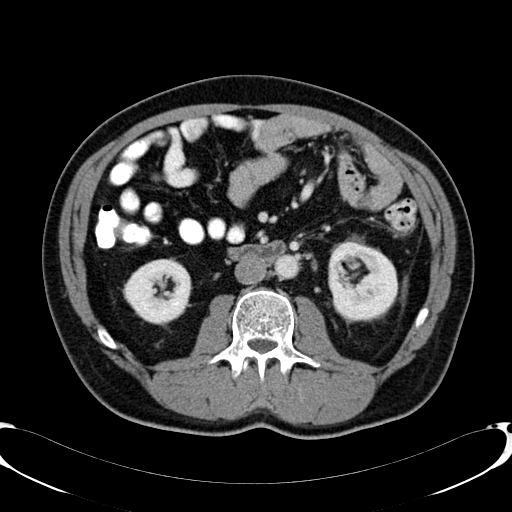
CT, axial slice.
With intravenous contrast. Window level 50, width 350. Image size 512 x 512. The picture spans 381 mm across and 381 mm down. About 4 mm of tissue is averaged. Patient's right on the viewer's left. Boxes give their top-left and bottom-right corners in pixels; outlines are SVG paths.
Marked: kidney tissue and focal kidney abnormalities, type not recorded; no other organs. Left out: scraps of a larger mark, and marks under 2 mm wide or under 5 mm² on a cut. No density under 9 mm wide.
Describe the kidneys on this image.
Right kidney tissue: outline M160 259H172L179 263L187 271L191 280V290L189 293L187 305L185 306L183 313L179 317L174 318L167 324H155L140 316L134 309L132 303L129 301L128 295L126 294V284L128 283L132 275L146 263Z; the slice crosses its lower pole. Left kidney tissue: outline M345 242L367 246L379 251L391 262L396 271L398 287L395 298L390 307L378 317L361 321H354L352 319L344 317L336 309L333 303V294L329 285V262L333 251Z.
Left renal lesion, at x1=345 y1=234 x2=366 y2=245; only its edge is cut here.
No focal abnormality is marked in the right kidney on this image.